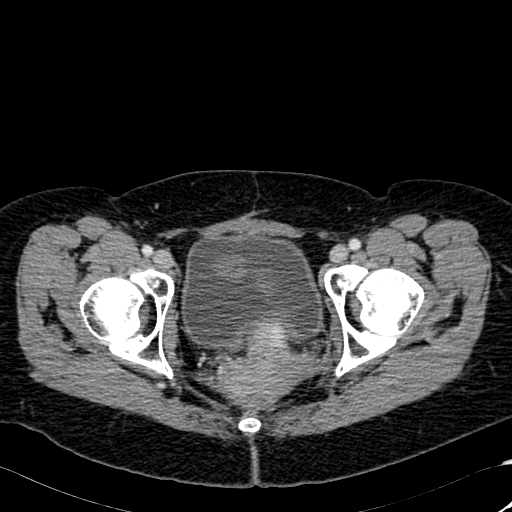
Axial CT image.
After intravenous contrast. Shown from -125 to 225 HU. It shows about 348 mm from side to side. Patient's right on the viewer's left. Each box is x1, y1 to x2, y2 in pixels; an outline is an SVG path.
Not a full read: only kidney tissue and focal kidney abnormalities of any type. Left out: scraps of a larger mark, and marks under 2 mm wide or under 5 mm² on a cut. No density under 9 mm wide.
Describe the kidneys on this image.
The slice lies below the level of the kidneys, by about 13 cm; no kidney tissue is cut.